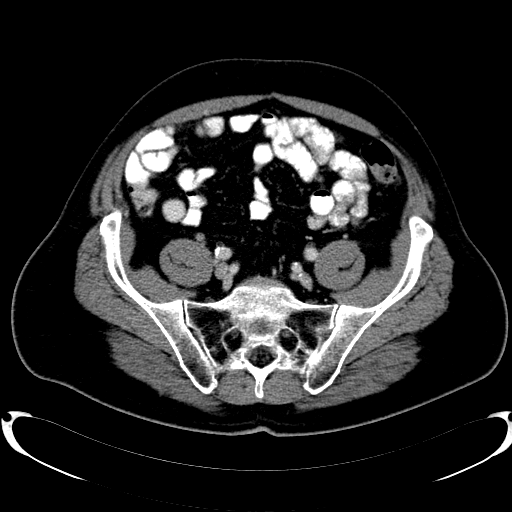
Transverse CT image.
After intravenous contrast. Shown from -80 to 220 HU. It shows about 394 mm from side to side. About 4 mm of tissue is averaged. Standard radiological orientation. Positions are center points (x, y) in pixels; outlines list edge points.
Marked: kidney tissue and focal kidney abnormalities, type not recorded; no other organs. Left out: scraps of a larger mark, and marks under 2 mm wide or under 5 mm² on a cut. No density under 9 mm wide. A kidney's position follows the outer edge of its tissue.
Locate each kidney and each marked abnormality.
The slice lies below the level of the kidneys, by about 8 cm; no kidney tissue is cut.